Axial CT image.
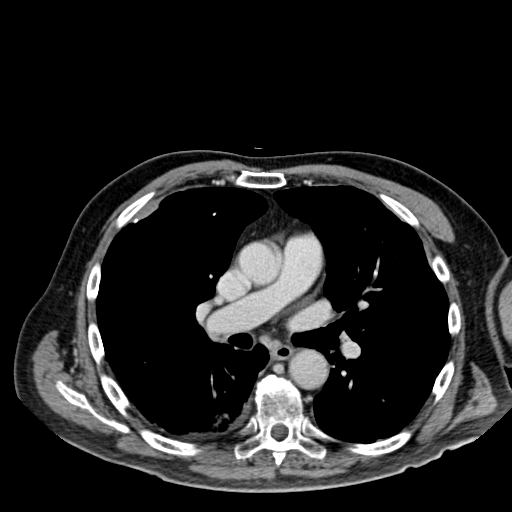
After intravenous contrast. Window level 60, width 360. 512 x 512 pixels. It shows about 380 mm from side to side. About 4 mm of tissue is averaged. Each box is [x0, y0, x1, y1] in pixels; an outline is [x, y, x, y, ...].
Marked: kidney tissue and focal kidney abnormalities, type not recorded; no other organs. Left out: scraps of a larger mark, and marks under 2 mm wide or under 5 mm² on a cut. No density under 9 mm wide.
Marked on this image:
No kidney is on this slice, which lies about 15 cm above the level of the kidney.